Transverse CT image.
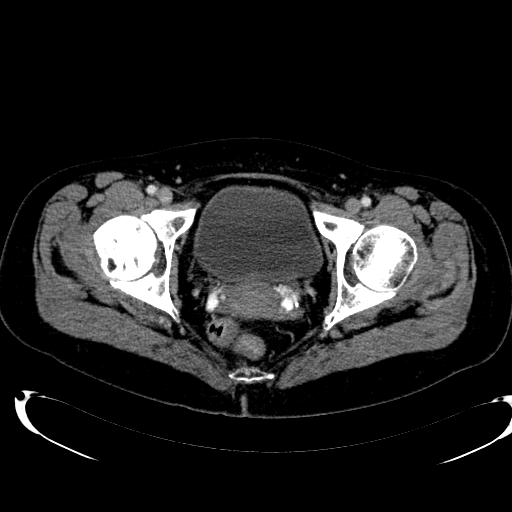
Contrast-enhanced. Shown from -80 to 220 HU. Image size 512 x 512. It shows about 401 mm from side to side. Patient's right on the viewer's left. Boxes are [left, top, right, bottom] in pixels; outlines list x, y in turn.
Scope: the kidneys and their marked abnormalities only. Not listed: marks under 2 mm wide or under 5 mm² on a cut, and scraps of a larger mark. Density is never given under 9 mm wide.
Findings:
The slice lies below the level of the kidneys, by roughly 13 cm; no kidney tissue is cut.